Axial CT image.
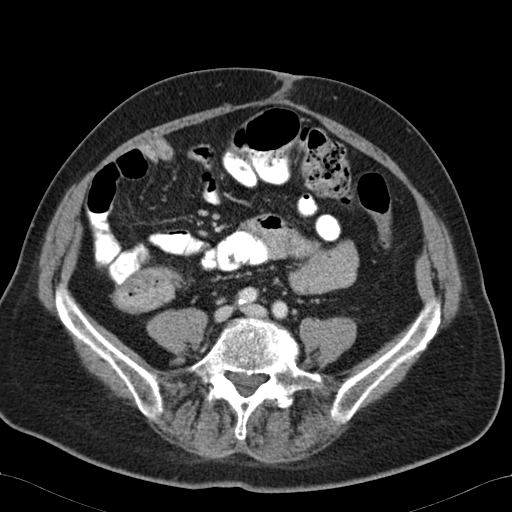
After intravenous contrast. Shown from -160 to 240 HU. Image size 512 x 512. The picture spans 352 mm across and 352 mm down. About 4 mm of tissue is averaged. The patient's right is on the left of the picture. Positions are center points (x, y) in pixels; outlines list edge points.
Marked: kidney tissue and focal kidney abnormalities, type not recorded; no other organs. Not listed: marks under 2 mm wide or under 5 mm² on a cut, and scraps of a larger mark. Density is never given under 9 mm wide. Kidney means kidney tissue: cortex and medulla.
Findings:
This slice is roughly 3 cm below the level of the kidney and shows no kidney.